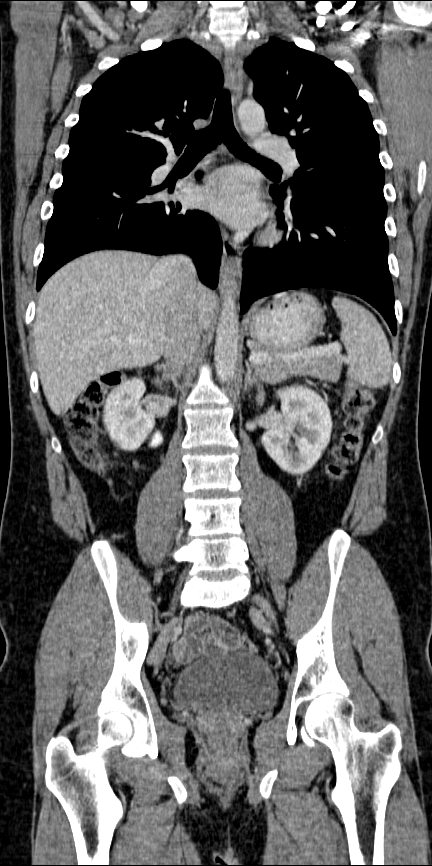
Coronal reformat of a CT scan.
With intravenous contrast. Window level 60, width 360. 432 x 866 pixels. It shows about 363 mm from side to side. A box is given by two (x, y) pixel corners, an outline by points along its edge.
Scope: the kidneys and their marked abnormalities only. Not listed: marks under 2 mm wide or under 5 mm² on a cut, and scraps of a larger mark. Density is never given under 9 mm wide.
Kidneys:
Right kidney tissue: (101, 375)-(156, 454). The left renal parenchyma is at (260, 386)-(334, 479).
No abnormality is recorded in either kidney on this cut.